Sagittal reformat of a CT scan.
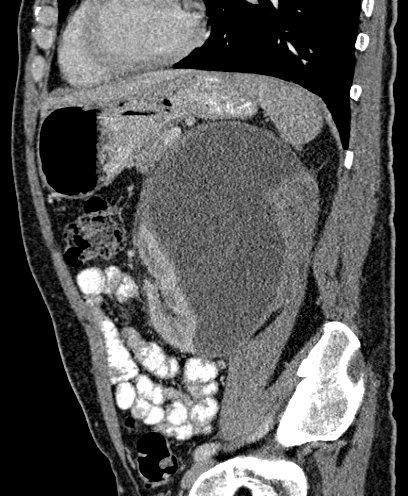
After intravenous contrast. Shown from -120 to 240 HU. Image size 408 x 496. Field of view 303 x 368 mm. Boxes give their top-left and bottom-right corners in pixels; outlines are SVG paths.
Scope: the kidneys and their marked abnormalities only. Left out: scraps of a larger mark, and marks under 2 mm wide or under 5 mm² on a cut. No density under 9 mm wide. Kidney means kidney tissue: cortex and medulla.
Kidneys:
Left kidney tissue: in two parts, outline M139 218L140 224L144 232L160 245L164 254L175 267L173 274L174 279L179 287L181 296L189 305V309L194 316L193 324L195 326L192 337L193 353L167 343L154 327L148 304L143 260L134 240L135 227Z and outline M294 158L307 173L315 180L316 199L318 207V223L315 239L302 261L297 286L289 302L284 306H279L275 305V302L280 295L279 287L285 277L281 270V265L288 248V245L285 236L277 224L271 211L272 195L273 190L280 182L287 179L295 173Z.
- The left kidney has a lesion of 17.6 x 11.8 cm, outline M215 122H244L248 125H254L259 128L269 130L270 135L275 140L285 146L294 157L295 174L281 182L274 190L272 196L271 209L288 243L286 256L281 266V269L285 276L279 289L280 296L275 303L277 305L282 306L274 311V315L255 330L250 340L246 344L225 354L216 356H201L195 354L191 348L194 329V317L190 312L189 307L180 296L179 288L173 277L175 268L163 254L160 247L144 233L140 225L139 203L141 189L151 174L165 160L168 147L170 144L181 136L193 131L200 125L211 124Z; attenuation near 20 HU, hypodense to the adjacent parenchyma (70 HU).